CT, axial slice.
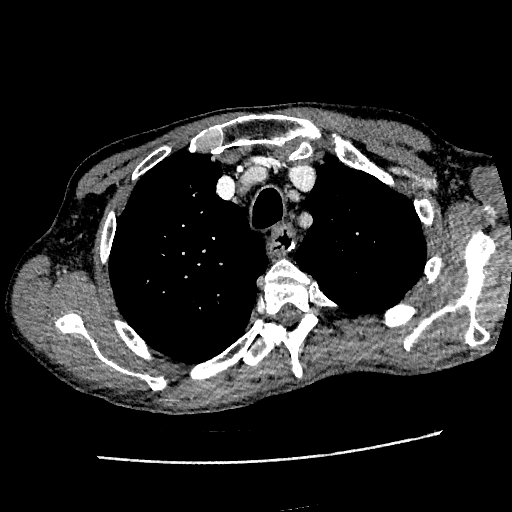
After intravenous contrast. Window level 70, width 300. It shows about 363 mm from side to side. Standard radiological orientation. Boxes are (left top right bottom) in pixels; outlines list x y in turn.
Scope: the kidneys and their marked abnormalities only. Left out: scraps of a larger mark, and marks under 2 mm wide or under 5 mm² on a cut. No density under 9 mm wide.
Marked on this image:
The slice lies above the level of the kidneys, by roughly 18 cm; no kidney tissue is cut.